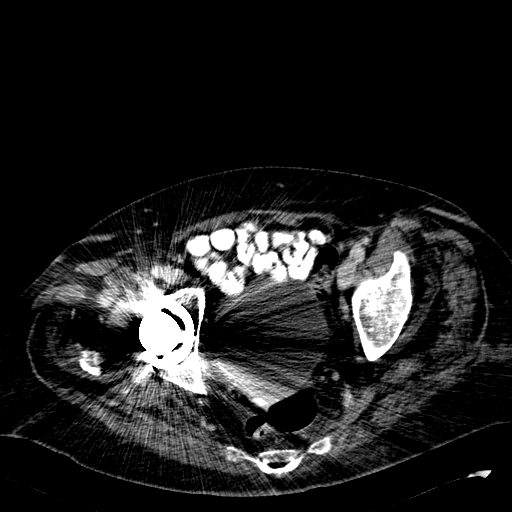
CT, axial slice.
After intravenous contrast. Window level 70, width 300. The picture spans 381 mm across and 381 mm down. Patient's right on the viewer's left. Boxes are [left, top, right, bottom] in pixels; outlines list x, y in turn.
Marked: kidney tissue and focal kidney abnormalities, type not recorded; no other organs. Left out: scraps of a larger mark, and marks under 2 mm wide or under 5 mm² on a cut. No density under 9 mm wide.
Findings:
This slice is about 12 cm below the level of the kidneys and shows no kidney.